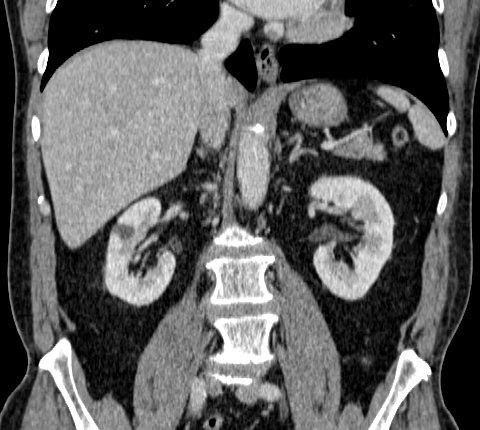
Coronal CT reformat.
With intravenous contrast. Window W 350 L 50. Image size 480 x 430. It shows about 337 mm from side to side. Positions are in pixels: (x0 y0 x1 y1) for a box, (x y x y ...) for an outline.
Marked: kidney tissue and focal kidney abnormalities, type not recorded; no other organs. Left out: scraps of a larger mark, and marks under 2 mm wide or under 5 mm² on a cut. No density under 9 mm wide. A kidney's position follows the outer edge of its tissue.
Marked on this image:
Right kidney tissue: outline (142 199 157 199 161 204 161 211 159 213 158 222 148 230 145 234 145 237 138 243 138 245 133 250 132 257 129 263 129 270 142 278 146 274 146 272 158 262 159 255 162 253 163 248 168 248 172 251 176 259 176 265 169 284 163 290 162 294 158 299 148 306 132 306 127 302 123 302 119 297 113 295 106 288 105 265 111 233 116 233 118 238 122 240 129 239 134 234 134 231 131 226 122 225 118 222 119 218 121 217 123 212 131 207 134 203 137 203). The left renal parenchyma is at (310 176 396 304).
The right kidney has a lesion of 16 by 12 mm, at (112 221 136 242); average density 20 HU, hypodense to the adjacent parenchyma (125 HU).
No focal abnormality is marked in the left kidney on this image.